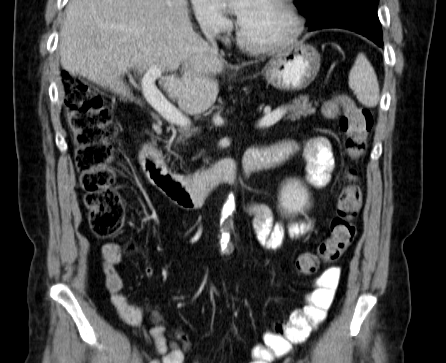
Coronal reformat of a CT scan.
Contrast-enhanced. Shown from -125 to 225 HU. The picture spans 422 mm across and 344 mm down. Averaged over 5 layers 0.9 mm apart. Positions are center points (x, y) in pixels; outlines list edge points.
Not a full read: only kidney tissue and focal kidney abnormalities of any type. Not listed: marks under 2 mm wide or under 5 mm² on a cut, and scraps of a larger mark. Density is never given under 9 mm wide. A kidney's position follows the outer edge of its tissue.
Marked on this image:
The right kidney is not seen on this cut. Left kidney tissue: outline (287, 181) (299, 181) (301, 182) (306, 188) (306, 191) (308, 195) (307, 206) (304, 210) (297, 214) (289, 214) (286, 212) (283, 212) (282, 210) (280, 195) (282, 191) (282, 187).
The left kidney shows no marked abnormality here.